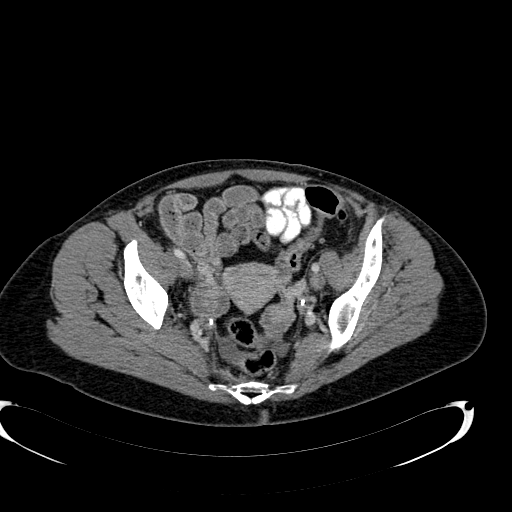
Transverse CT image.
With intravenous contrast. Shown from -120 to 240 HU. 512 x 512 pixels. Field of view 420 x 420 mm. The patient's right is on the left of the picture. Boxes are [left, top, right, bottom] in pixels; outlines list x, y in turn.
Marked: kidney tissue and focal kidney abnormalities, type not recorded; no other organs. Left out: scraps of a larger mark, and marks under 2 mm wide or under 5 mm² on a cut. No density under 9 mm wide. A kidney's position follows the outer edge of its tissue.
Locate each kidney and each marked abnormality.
No kidney is on this slice, which lies about 13 cm below the level of the kidneys.